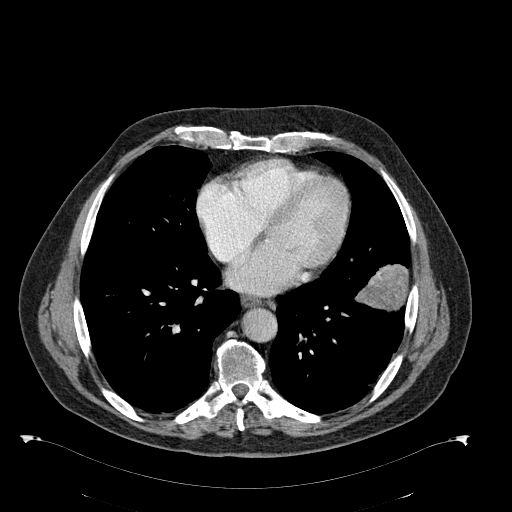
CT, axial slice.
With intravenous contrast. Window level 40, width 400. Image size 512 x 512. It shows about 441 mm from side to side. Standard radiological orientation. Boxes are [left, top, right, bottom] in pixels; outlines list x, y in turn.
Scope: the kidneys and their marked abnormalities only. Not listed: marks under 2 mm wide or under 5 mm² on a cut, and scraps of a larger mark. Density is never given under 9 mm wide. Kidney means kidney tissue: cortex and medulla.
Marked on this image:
This slice is about 7 cm above the level of the kidneys and shows no kidney.